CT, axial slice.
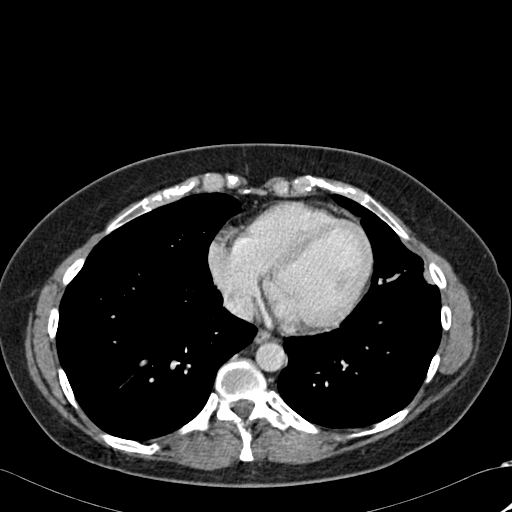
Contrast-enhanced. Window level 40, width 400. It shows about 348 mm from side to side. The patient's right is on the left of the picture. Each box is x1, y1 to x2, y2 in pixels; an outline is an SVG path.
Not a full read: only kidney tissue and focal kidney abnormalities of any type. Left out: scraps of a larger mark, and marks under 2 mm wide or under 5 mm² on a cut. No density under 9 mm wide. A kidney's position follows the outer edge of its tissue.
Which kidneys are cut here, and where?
This slice is roughly 7 cm above the level of the kidneys and shows no kidney.
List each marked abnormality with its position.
None.